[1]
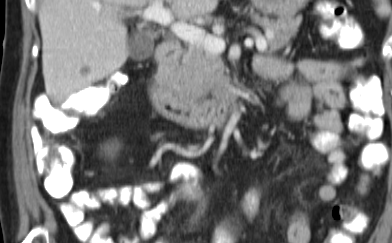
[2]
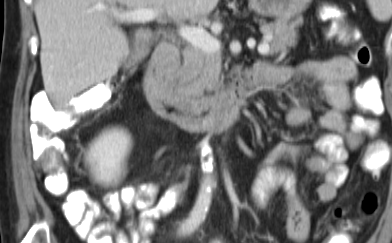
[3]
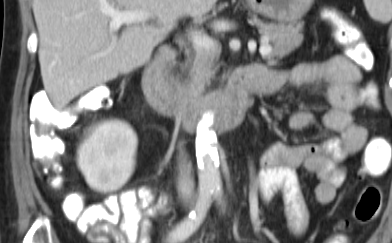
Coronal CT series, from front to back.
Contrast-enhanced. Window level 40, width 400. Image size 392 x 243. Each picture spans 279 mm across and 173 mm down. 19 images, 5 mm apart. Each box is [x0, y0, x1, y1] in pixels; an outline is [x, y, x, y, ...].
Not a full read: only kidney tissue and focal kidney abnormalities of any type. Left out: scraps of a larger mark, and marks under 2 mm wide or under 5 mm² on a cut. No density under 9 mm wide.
Right kidney: first seen on image 2. Image 3: right kidney [76, 120, 139, 194]. Images 1 to 3: no focal abnormality recorded.
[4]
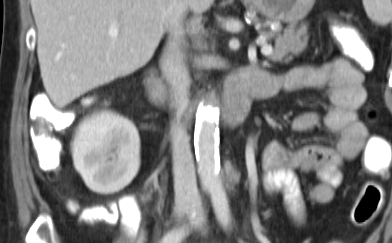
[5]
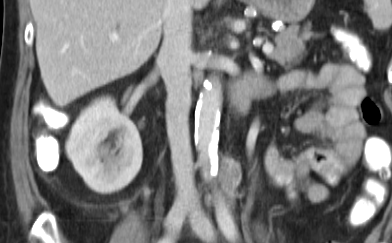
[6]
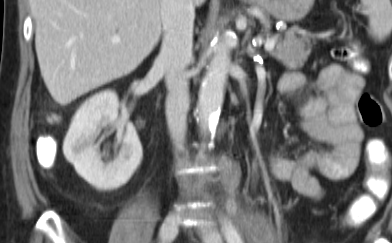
Image 4: right kidney [71, 111, 142, 196]. Images 4 to 6: no focal abnormality recorded.
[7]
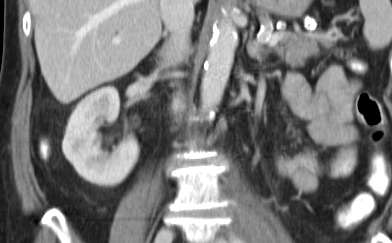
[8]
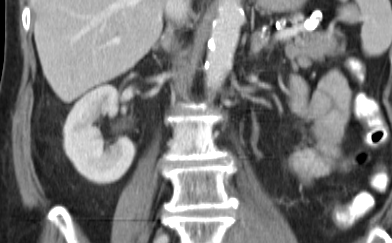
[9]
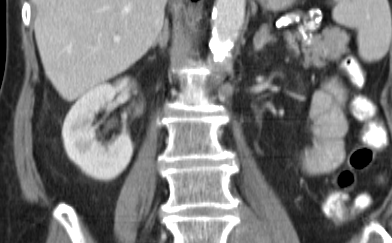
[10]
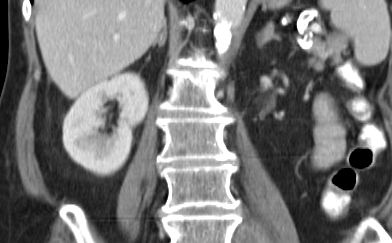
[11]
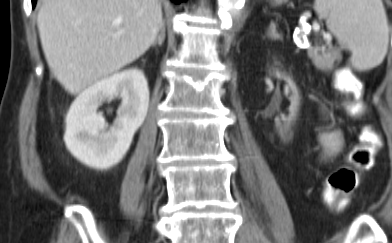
Left kidney: first seen on image 11. On image 8, right kidney [62, 82, 137, 185]. Images 7 to 11: no focal abnormality recorded.
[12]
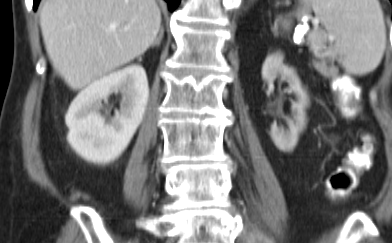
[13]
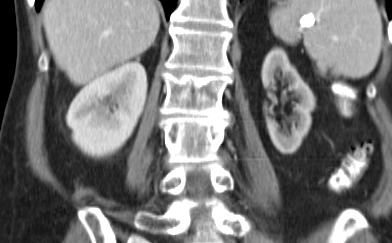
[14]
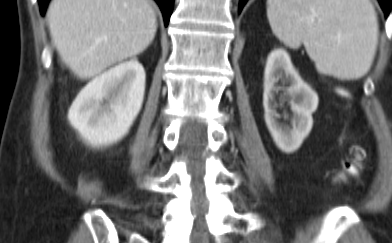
Image 14: right kidney [66, 57, 148, 149] and left kidney [261, 44, 320, 155]. Images 12 to 14: no focal abnormality recorded.
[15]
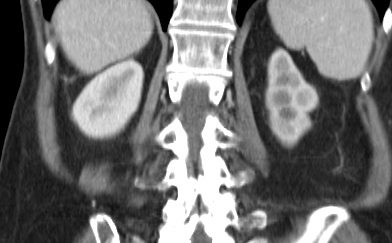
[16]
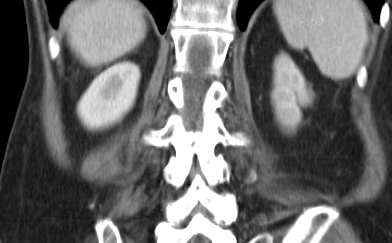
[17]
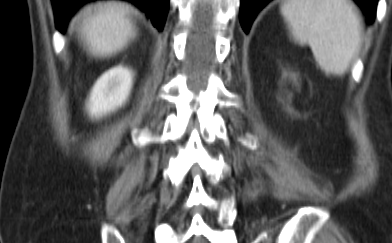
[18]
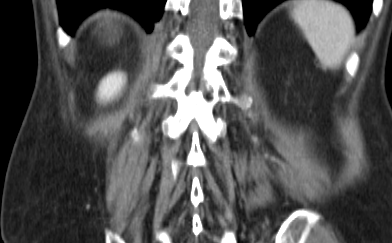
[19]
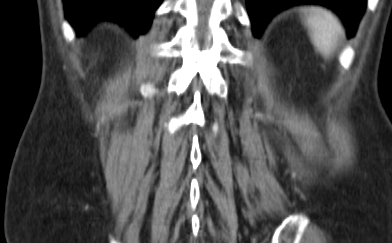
On image 18, right kidney [96, 69, 128, 103]. Images 15 to 19: no focal abnormality recorded. The left kidney ends on image 16. The right kidney ends on image 18.
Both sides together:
The right kidney measures about 11.5 cm from pole to pole (tissue volume about 160 mL), with no marked focal abnormalities.
The left kidney measures about 7.5 cm from pole to pole (tissue volume about 30 mL), with no marked focal abnormalities.